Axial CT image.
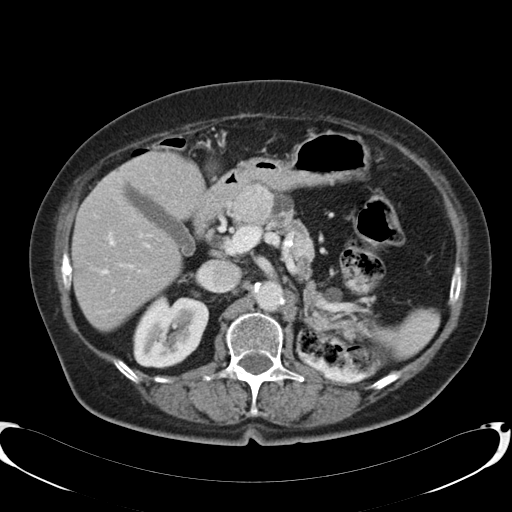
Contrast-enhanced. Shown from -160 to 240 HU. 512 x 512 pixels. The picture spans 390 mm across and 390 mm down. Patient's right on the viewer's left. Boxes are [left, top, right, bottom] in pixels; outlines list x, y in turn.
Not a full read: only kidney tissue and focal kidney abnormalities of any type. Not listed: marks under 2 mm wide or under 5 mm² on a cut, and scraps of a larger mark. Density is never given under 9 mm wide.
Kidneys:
Right kidney tissue: outline [160, 298, 167, 299, 170, 307, 174, 305, 181, 298, 193, 299, 194, 301, 201, 302, 206, 306, 209, 312, 209, 318, 205, 330, 202, 333, 200, 344, 192, 353, 190, 353, 184, 360, 178, 362, 177, 364, 165, 366, 164, 368, 155, 368, 154, 366, 143, 366, 138, 364, 134, 354, 134, 339, 135, 332, 137, 331, 137, 328, 143, 315], cut through its upper pole. The left kidney is absent.
The right kidney shows no marked focal abnormality here.